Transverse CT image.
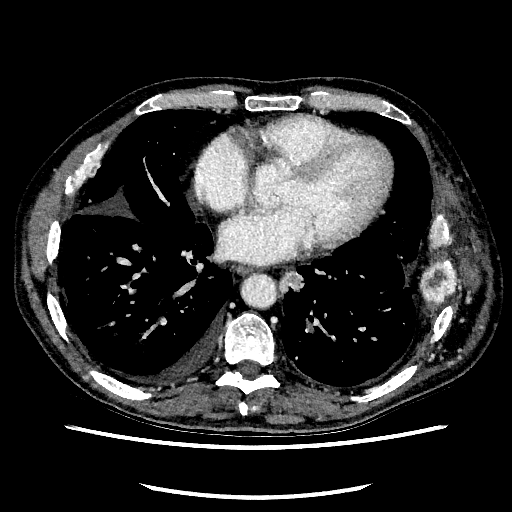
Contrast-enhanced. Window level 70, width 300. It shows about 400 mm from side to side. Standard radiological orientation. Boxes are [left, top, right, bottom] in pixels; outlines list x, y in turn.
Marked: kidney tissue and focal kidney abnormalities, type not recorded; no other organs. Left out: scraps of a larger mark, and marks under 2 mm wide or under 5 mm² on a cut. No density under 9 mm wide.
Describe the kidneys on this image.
The slice lies above the level of the kidneys, by about 7 cm; no kidney tissue is cut.